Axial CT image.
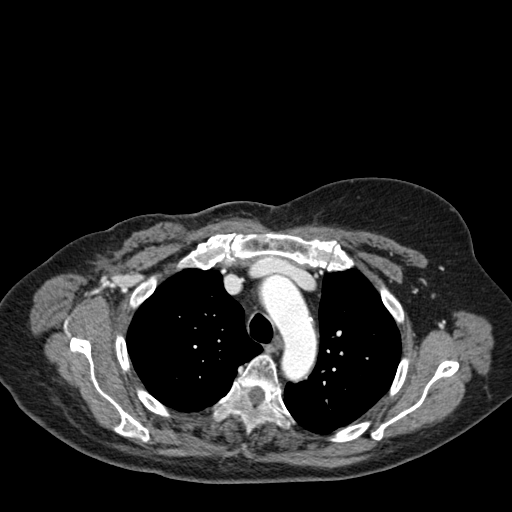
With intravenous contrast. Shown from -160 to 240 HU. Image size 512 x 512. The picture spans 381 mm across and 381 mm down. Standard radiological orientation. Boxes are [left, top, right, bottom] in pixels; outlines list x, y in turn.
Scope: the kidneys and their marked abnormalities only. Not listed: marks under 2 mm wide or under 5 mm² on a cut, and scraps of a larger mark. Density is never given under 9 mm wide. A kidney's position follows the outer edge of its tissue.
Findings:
The slice lies above the level of the kidneys, by about 16 cm; no kidney tissue is cut.